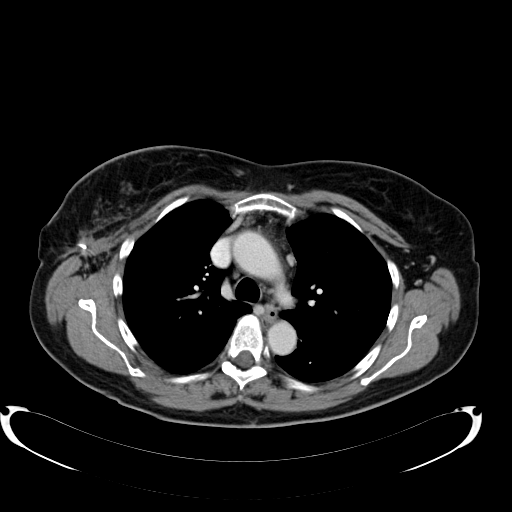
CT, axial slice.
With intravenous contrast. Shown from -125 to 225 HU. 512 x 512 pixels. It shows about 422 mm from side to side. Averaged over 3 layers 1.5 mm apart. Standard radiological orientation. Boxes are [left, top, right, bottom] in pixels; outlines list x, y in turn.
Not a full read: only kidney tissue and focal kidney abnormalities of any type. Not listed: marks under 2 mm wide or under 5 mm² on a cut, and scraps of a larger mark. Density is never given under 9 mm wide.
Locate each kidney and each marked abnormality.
This slice is roughly 16 cm above the level of the kidneys and shows no kidney.